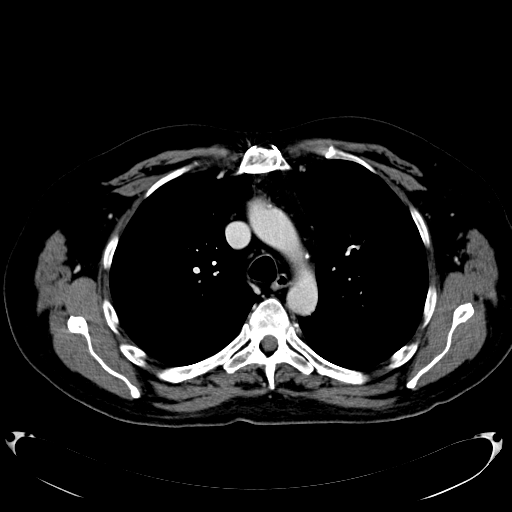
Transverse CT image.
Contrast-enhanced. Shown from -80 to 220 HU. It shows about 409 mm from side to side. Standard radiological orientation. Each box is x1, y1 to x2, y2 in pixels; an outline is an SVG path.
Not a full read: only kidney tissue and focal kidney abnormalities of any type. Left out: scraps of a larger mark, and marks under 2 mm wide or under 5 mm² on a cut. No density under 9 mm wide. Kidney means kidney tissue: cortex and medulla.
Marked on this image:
This slice is roughly 17 cm above the level of the kidneys and shows no kidney.